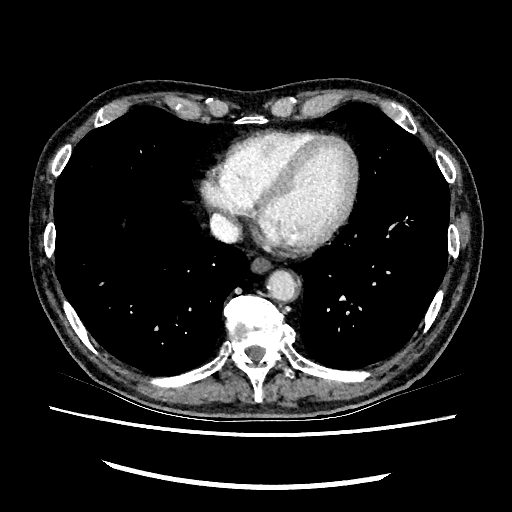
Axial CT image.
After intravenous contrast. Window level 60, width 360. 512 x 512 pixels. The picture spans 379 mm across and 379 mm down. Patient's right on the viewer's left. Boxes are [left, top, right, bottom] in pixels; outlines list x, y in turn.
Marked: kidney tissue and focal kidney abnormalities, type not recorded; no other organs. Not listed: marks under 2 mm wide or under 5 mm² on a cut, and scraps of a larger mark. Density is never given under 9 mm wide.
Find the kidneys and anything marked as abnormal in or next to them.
The slice lies above the level of the kidneys, by about 8 cm; no kidney tissue is cut.